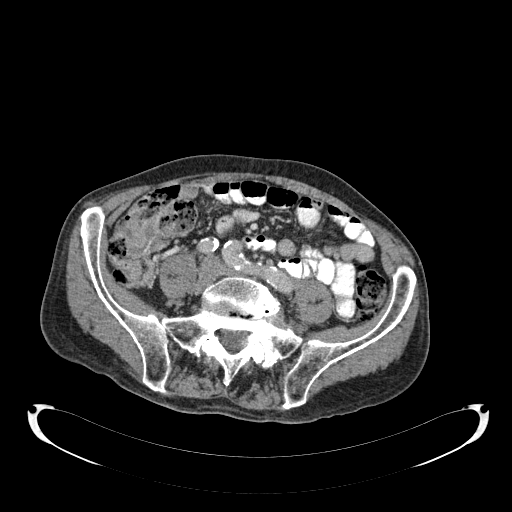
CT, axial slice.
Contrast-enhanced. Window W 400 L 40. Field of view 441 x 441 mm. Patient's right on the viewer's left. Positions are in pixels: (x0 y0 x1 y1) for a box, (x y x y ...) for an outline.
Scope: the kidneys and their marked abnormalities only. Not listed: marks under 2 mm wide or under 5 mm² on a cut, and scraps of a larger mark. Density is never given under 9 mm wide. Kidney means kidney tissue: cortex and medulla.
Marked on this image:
No kidney is on this slice, which lies less than 3 cm below the level of the kidneys.